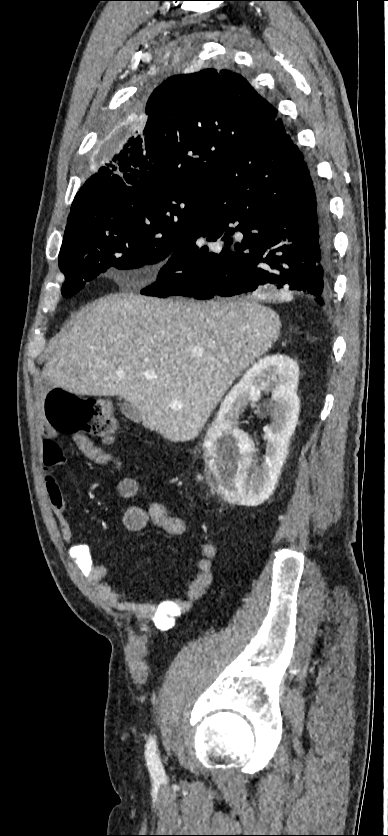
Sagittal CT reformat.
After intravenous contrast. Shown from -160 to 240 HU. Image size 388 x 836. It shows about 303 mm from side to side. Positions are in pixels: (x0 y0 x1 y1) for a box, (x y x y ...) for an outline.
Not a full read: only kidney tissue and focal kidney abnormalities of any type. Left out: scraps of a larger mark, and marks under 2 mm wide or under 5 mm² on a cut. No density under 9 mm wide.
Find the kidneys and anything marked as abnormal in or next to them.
Right kidney tissue: outline (276 353 287 355 293 359 298 365 297 394 300 408 297 425 289 441 288 456 281 468 276 488 270 498 265 503 257 507 244 507 239 506 238 504 231 504 224 498 223 495 219 494 215 488 225 488 228 491 232 492 236 490 232 486 232 477 237 471 238 461 241 457 237 447 237 441 231 434 225 431 224 431 223 435 216 441 215 459 218 470 218 479 212 474 210 474 205 477 204 438 207 432 214 424 222 402 234 386 239 382 239 380 243 377 244 374 258 360 268 355).
48 by 29 mm focal lesion of the right kidney, anterior lower pole, outline (223 431 232 434 236 438 237 446 241 456 238 462 237 472 232 479 232 485 234 486 236 491 235 492 227 491 224 488 215 488 212 485 208 484 207 482 207 476 209 474 213 474 217 479 219 477 215 460 215 443 216 440 223 434); average density 35 HU, darker than the nearby kidney tissue (about 135 HU).